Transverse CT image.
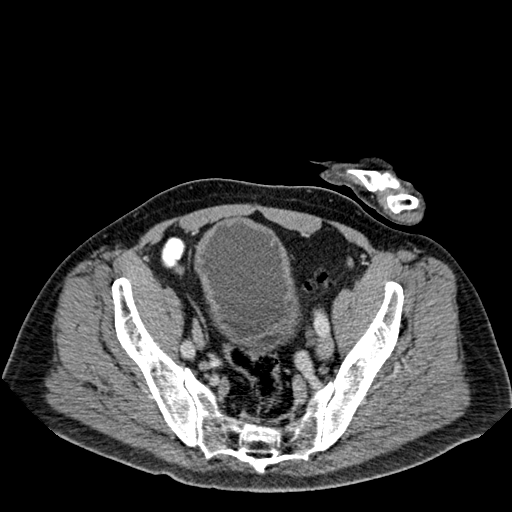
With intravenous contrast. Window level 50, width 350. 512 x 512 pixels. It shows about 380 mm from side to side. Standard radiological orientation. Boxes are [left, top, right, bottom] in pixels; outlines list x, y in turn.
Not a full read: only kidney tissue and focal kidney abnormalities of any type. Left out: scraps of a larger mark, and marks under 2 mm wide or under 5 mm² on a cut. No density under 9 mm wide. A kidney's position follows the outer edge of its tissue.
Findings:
No kidney is on this slice, which lies about 10 cm below the level of the kidney.